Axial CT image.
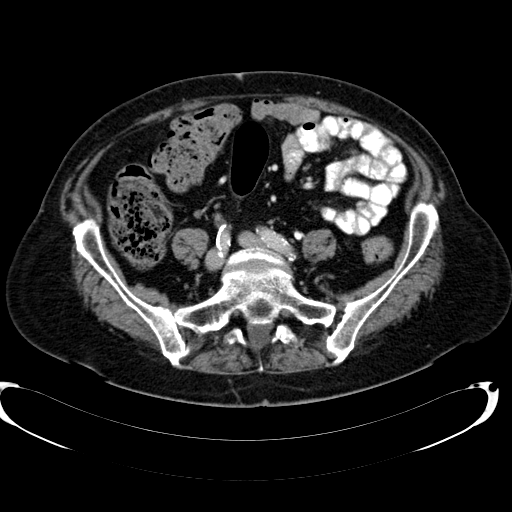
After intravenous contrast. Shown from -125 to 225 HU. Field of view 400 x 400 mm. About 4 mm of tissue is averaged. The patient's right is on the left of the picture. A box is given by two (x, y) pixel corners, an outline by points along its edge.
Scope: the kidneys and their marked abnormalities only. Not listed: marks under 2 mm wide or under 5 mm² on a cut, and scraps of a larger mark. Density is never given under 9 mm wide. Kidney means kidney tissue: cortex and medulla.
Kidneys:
No kidney is on this slice, which lies roughly 3 cm below the level of the kidneys.